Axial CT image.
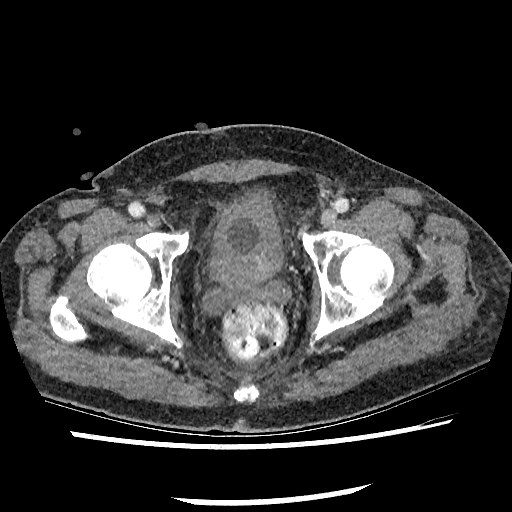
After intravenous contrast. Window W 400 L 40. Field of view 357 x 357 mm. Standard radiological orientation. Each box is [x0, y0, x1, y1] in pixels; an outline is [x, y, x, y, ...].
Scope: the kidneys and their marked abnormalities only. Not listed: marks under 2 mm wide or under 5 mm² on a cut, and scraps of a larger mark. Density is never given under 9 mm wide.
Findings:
The slice lies below the level of the kidneys, by about 11 cm; no kidney tissue is cut.